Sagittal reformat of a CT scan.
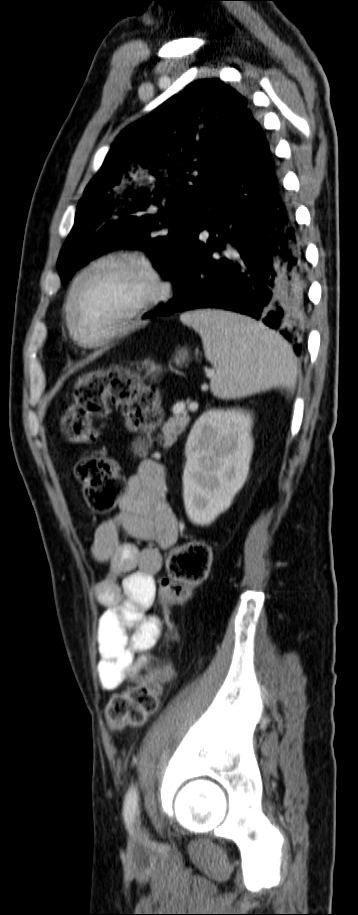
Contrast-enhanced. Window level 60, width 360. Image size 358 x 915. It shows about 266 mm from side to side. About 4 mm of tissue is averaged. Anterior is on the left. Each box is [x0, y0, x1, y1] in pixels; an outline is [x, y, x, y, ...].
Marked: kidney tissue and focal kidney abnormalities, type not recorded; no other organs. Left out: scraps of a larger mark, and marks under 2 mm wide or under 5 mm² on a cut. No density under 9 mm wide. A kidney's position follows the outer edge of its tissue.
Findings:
The left renal parenchyma is at [181, 407, 256, 528].
No focal lesion is recorded in the left kidney on this cut.